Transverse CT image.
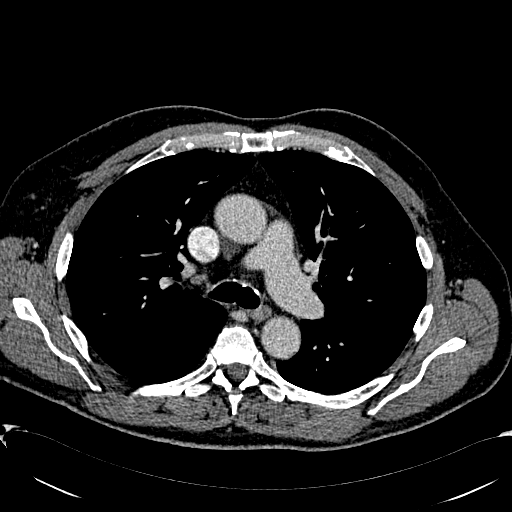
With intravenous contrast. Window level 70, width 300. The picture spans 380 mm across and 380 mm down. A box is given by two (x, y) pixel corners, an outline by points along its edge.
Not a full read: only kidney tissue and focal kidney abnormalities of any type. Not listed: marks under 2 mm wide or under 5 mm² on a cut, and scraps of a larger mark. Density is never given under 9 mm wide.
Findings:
No kidney is on this slice, which lies roughly 18 cm above the level of the kidney.